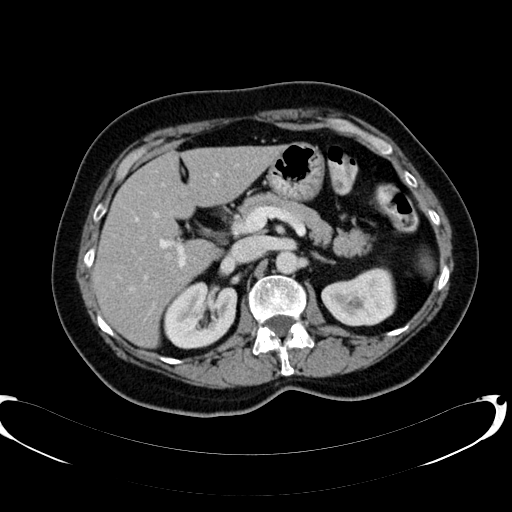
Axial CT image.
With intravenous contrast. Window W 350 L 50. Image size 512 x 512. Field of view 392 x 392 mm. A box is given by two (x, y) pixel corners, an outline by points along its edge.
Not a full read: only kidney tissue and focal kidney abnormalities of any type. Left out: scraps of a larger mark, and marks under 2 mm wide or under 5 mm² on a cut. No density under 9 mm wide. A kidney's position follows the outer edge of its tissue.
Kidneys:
The right renal parenchyma is at (164, 281)-(239, 351). Left kidney (319, 267)-(396, 328), at the level of its upper pole.
No focal abnormality is recorded in either kidney on this cut.